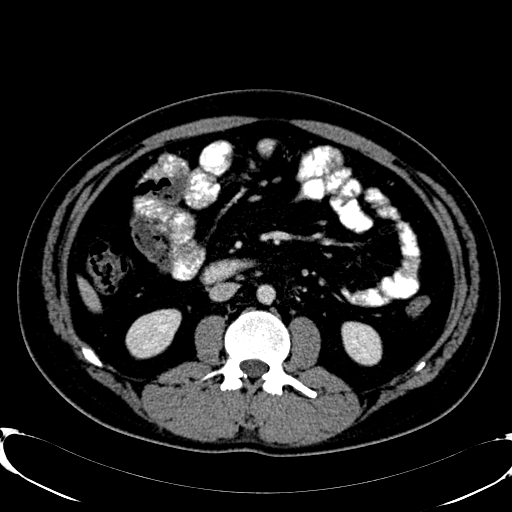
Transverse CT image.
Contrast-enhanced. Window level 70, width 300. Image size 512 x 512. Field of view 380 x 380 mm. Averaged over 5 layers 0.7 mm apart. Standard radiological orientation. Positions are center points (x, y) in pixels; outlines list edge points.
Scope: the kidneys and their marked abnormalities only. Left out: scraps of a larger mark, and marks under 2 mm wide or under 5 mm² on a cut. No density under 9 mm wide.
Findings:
Right kidney tissue: outline (166, 309) (177, 310) (181, 313) (181, 323) (179, 324) (178, 330) (175, 332) (171, 344) (162, 353) (157, 354) (154, 357) (139, 358) (133, 356) (131, 351) (126, 347) (126, 336) (133, 323) (143, 315) (153, 313) (154, 311), cut through its lower pole. Left kidney tissue: outline (346, 323) (365, 324) (371, 327) (379, 336) (382, 346) (382, 354) (380, 359) (375, 364) (360, 365) (347, 352) (343, 342) (343, 327), at the level of its lower pole.
No focal abnormality is marked in either kidney on this image.